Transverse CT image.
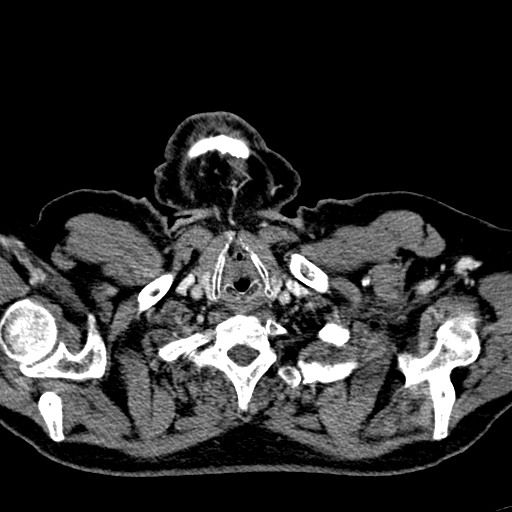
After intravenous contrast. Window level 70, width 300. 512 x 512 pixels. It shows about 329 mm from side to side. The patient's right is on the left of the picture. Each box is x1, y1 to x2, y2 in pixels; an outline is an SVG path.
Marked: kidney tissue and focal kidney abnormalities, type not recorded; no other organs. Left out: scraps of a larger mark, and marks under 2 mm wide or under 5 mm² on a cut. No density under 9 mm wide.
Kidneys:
This slice is about 23 cm above the level of the kidneys and shows no kidney.